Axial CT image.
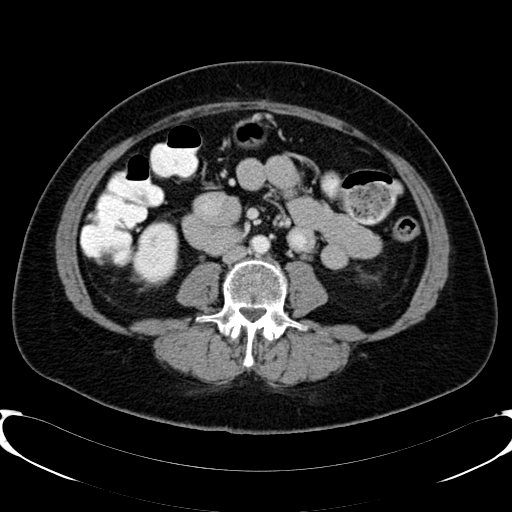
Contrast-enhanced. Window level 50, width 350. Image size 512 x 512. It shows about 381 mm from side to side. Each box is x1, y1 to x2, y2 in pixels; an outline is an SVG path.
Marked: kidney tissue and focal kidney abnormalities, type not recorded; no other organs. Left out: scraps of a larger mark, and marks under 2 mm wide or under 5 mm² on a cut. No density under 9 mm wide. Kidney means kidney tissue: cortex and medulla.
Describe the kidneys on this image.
The right renal parenchyma is at x1=133 y1=221 x2=182 y2=284. The left kidney is barely touched by this cut.
The right kidney has a focal lesion of 6 by 4 mm, medial part, at x1=175 y1=257 x2=183 y2=268.